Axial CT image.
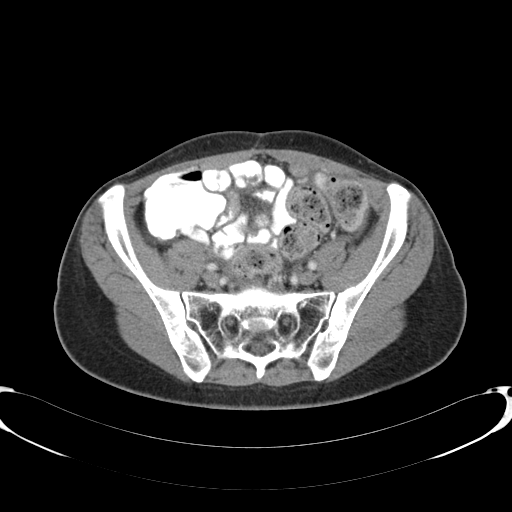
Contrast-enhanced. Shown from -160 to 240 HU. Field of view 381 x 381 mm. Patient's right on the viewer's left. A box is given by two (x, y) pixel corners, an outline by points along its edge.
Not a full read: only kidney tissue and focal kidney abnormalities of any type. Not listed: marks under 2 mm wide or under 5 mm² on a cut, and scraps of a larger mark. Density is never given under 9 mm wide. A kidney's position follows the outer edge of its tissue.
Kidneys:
The slice lies below the level of the kidneys, by roughly 7 cm; no kidney tissue is cut.